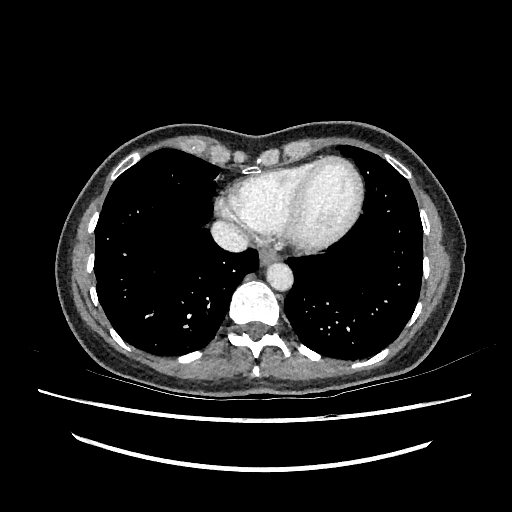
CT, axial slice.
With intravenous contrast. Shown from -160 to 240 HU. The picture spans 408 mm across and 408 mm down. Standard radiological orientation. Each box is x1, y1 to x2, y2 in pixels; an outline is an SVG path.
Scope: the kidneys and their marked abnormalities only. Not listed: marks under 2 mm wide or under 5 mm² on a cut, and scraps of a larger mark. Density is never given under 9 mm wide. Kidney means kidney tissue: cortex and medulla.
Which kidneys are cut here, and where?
This slice is roughly 4 cm above the level of the kidneys and shows no kidney.
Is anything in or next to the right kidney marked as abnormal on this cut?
No.
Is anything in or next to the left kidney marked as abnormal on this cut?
No.